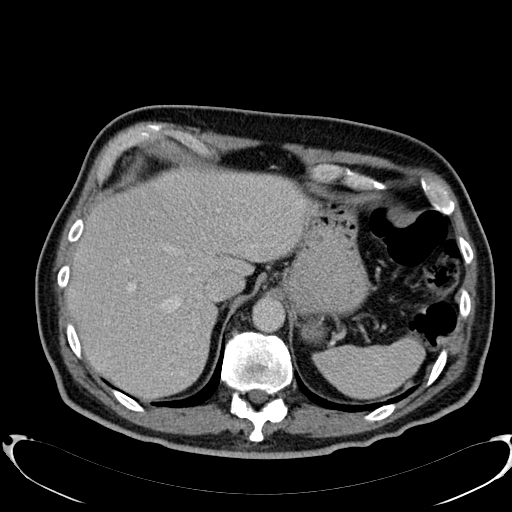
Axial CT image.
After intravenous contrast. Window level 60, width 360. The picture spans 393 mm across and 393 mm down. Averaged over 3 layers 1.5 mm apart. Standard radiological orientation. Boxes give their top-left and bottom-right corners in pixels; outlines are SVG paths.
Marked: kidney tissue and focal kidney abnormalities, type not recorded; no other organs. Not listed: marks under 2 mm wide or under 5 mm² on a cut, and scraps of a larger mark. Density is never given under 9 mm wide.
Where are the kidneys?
The slice lies above the level of the kidneys, by roughly 4 cm; no kidney tissue is cut.
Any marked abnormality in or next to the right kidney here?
No.
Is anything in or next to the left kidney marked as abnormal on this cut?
No.